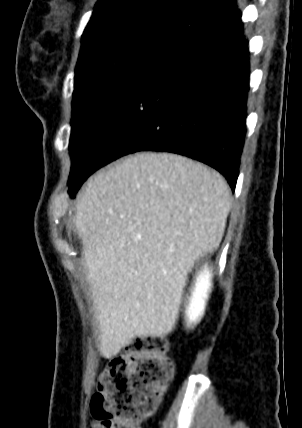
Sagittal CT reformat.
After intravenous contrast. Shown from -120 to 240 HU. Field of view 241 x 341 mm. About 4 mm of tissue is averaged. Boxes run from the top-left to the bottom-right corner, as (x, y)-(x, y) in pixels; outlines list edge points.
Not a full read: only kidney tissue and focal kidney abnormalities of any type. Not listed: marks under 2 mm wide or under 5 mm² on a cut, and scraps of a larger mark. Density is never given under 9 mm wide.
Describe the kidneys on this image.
Right kidney tissue: outline (200, 267) (209, 268) (209, 271) (211, 273) (210, 276) (212, 280) (212, 287) (209, 293) (209, 300) (202, 313) (200, 322) (195, 324) (192, 327) (188, 327) (189, 325) (185, 323) (187, 300) (194, 288) (195, 283) (194, 277) (198, 268).
The right kidney shows no marked lesion here.